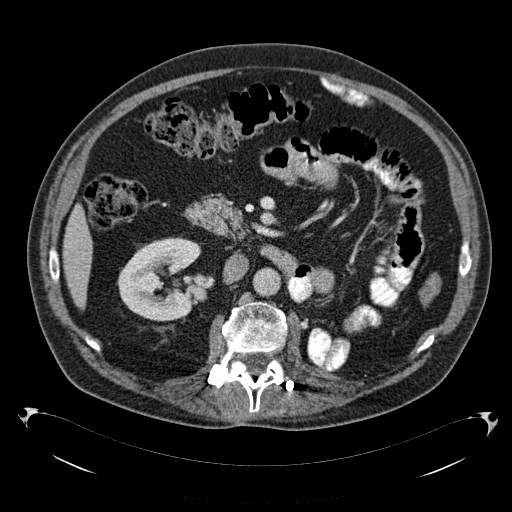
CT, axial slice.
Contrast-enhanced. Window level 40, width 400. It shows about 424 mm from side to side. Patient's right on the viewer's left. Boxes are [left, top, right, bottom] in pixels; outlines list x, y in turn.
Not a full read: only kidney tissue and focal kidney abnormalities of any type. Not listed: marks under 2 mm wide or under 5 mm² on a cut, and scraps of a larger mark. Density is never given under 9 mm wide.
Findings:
Right kidney [117, 238, 202, 322], cut through its mid portion. The left kidney is absent.
The right kidney shows no marked focal lesion here.